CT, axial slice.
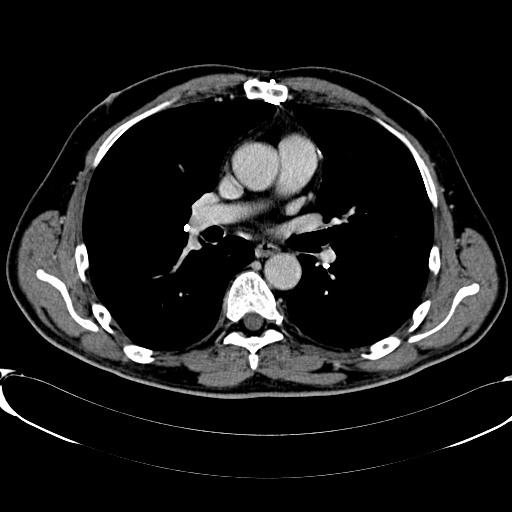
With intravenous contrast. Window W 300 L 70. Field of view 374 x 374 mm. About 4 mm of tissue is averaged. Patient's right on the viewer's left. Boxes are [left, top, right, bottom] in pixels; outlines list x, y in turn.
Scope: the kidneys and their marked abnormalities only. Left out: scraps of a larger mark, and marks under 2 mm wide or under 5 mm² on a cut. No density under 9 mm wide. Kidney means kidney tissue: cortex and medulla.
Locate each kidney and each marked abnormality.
No kidney is on this slice, which lies roughly 13 cm above the level of the kidneys.